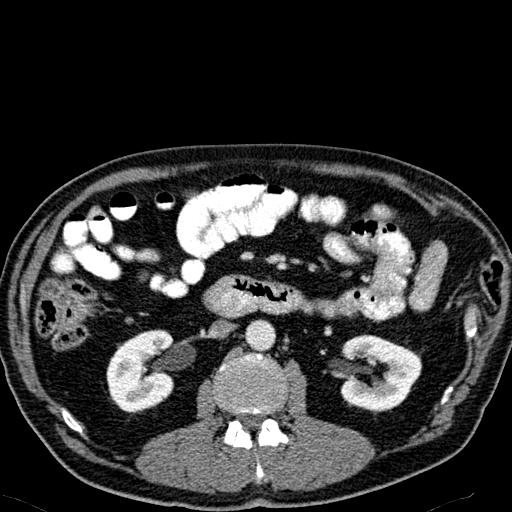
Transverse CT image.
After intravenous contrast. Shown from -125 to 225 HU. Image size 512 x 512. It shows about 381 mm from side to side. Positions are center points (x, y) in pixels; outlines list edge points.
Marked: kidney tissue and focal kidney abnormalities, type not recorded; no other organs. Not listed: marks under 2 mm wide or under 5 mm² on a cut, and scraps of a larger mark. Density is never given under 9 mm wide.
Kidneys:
Right kidney tissue: outline (151, 330) (164, 330) (165, 332) (167, 332) (172, 337) (172, 345) (170, 345) (164, 351) (144, 361) (144, 363) (142, 364) (144, 372) (142, 373) (141, 379) (143, 380) (148, 376) (155, 374) (168, 375) (172, 380) (173, 387) (171, 394) (167, 398) (162, 395) (161, 402) (156, 404) (155, 406) (149, 407) (148, 409) (138, 411) (122, 410) (114, 402) (112, 399) (112, 395) (110, 394) (107, 382) (107, 371) (110, 361) (122, 345) (127, 343) (134, 337) (140, 335) (141, 333) (150, 332). Left kidney tissue: outline (359, 336) (375, 336) (379, 337) (380, 339) (390, 341) (391, 343) (399, 345) (400, 347) (409, 349) (410, 351) (415, 353) (421, 360) (421, 374) (411, 387) (406, 399) (398, 406) (393, 407) (390, 410) (374, 411) (364, 409) (363, 407) (355, 406) (354, 404) (347, 402) (344, 399) (343, 395) (341, 394) (341, 387) (348, 379) (356, 379) (358, 382) (364, 383) (368, 387) (371, 387) (375, 380) (382, 380) (384, 378) (388, 368) (390, 367) (386, 363) (382, 363) (381, 361) (375, 360) (373, 357) (354, 357) (353, 359) (348, 359) (343, 351) (344, 344) (347, 341).
Right renal focal lesion, at center (163, 398); under 5 mm on this cut.
No focal lesion is recorded in the left kidney on this cut.